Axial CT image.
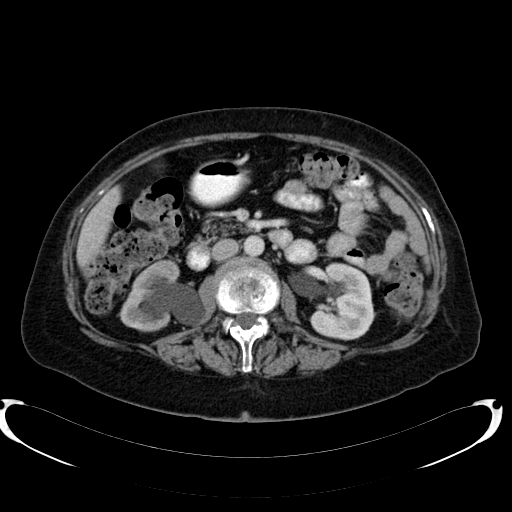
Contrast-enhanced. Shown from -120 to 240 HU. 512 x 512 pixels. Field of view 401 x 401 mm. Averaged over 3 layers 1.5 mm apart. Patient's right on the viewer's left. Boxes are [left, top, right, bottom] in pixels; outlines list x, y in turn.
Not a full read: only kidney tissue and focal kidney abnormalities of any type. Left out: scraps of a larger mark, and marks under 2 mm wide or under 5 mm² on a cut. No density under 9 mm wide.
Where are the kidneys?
Right kidney tissue: [119, 259, 181, 333]. Left kidney [308, 261, 377, 342], at the level of its middle third.
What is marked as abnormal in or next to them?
No focal abnormality is marked in either kidney on this image.